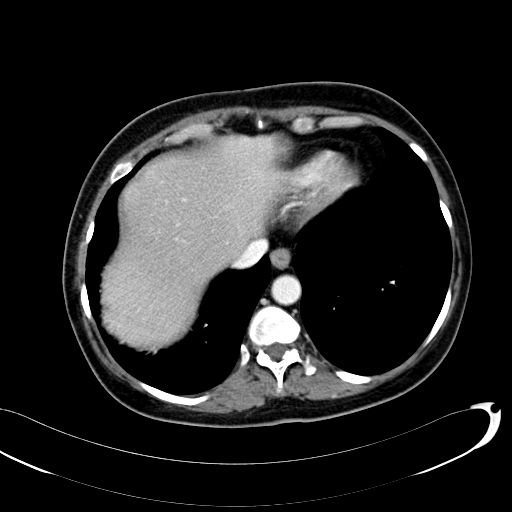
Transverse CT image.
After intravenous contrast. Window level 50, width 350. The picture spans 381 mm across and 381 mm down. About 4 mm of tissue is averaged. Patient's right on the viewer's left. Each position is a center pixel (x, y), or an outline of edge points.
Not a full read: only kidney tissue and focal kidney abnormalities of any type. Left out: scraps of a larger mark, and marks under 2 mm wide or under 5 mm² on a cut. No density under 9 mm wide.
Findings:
This slice is roughly 7 cm above the level of the kidneys and shows no kidney.